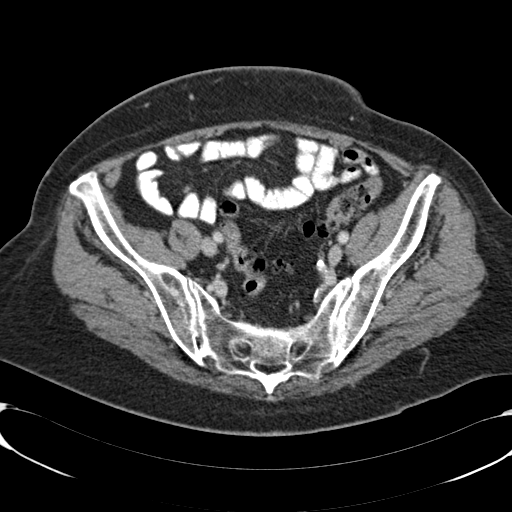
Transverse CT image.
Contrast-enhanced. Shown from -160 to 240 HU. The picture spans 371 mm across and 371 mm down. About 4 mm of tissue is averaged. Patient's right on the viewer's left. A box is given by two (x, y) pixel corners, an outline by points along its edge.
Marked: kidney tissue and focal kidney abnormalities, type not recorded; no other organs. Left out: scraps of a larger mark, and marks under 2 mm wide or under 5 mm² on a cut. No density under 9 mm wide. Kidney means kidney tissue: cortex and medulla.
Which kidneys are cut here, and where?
No kidney is on this slice, which lies roughly 9 cm below the level of the kidneys.
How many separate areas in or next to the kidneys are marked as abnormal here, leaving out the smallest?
None.